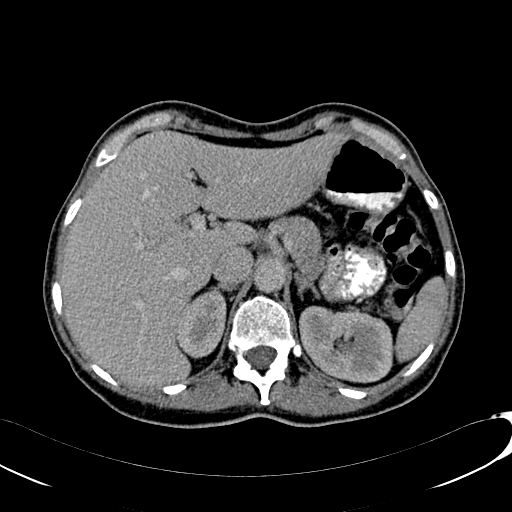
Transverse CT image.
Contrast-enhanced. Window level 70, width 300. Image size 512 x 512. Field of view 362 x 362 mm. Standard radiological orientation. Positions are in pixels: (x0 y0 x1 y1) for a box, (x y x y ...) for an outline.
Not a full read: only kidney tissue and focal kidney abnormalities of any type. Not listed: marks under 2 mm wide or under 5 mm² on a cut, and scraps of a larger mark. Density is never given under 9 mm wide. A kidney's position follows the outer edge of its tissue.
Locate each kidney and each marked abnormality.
Right kidney tissue: outline (211 291 219 293 223 300 225 298 226 324 223 331 223 335 221 336 217 345 206 355 199 357 192 356 183 348 181 344 178 335 180 321 185 311 193 301 201 295), cut through its upper third. Left kidney tissue: outline (308 307 327 308 328 310 331 310 333 313 368 314 372 315 373 317 379 318 380 320 385 322 389 327 390 334 392 335 392 368 389 370 389 372 382 379 377 380 376 382 357 383 351 382 349 380 335 378 334 376 328 375 326 372 318 368 313 360 308 356 306 349 304 348 303 343 301 342 299 321 300 315).
No focal abnormality is marked in either kidney on this image.